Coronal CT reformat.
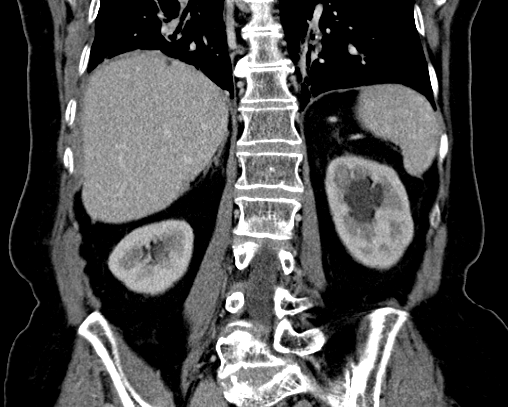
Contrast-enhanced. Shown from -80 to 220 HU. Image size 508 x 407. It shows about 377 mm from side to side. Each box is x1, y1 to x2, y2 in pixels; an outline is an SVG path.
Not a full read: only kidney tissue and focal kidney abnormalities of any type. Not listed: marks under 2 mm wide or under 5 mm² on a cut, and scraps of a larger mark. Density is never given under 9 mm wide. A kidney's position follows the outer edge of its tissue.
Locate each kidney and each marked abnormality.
Right kidney x1=106 y1=218 x2=196 y2=295. Left kidney x1=323 y1=154 x2=416 y2=270.
No focal abnormality is marked in either kidney on this image.